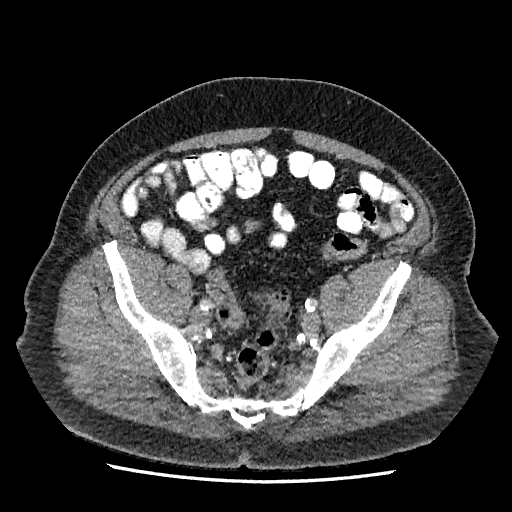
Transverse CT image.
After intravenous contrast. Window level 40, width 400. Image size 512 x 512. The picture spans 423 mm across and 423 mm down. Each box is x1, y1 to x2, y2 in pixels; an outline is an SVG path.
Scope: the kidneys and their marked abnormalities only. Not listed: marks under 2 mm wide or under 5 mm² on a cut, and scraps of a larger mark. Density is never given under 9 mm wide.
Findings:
The slice lies below the level of the kidneys, by roughly 7 cm; no kidney tissue is cut.